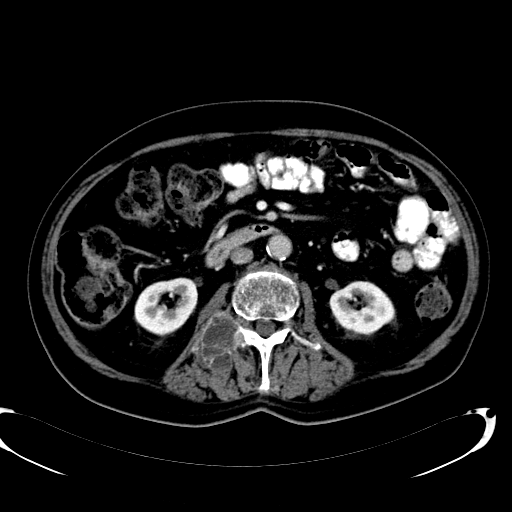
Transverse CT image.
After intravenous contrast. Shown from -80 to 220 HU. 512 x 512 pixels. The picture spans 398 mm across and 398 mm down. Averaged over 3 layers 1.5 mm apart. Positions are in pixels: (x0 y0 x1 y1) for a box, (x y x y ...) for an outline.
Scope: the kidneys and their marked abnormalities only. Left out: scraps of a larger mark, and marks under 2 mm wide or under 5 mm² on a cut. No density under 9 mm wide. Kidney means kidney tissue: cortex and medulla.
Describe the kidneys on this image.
Right kidney tissue: (132 276 199 337). The left renal parenchyma is at (328 279 397 336); the slice crosses its lower third.
The right kidney shows no marked focal abnormality here.